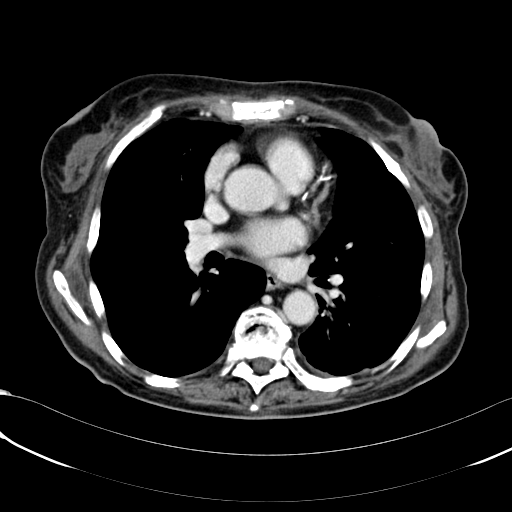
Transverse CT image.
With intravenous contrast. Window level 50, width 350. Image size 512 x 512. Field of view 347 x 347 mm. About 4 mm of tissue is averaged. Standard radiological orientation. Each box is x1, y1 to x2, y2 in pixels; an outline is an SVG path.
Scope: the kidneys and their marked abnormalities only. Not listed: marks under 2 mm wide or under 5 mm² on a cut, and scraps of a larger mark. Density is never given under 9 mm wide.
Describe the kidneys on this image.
No kidney is on this slice, which lies about 9 cm above the level of the kidneys.